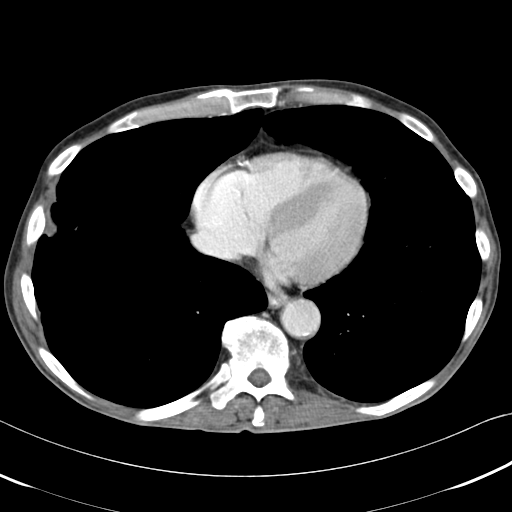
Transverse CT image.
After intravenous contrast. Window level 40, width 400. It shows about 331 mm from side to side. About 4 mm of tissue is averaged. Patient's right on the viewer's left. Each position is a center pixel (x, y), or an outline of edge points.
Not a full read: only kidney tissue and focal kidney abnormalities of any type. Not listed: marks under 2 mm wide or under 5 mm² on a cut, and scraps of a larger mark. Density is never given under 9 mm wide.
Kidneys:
No kidney is on this slice, which lies roughly 5 cm above the level of the kidneys.